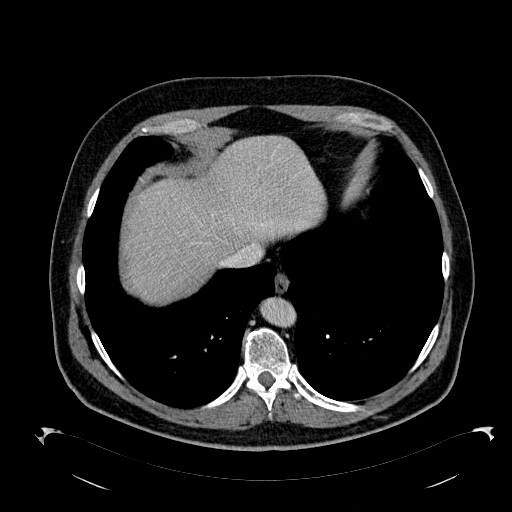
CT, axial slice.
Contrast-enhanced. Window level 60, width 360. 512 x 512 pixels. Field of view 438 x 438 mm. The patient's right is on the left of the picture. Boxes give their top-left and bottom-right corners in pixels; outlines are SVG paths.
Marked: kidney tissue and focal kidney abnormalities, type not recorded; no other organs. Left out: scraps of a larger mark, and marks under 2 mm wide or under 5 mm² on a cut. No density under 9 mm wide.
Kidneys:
The slice lies above the level of the kidneys, by roughly 7 cm; no kidney tissue is cut.